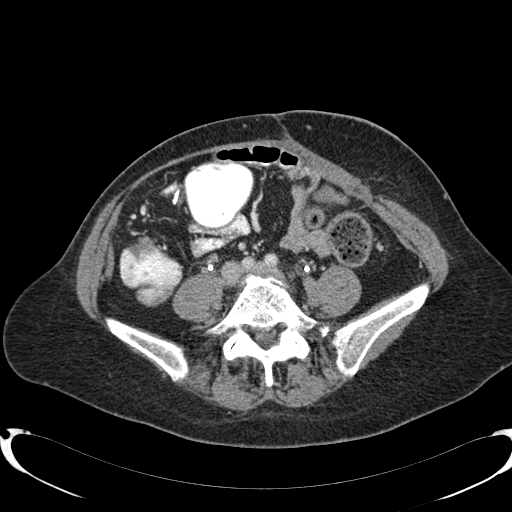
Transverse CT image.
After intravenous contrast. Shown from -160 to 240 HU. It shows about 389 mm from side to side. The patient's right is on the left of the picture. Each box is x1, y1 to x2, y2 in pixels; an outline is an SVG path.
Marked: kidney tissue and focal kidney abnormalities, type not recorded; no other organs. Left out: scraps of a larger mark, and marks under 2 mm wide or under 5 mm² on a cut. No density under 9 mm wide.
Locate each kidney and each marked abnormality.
No kidney is on this slice, which lies about 5 cm below the level of the kidneys.